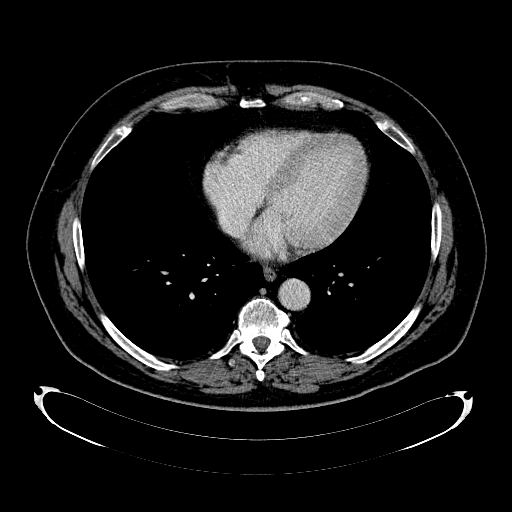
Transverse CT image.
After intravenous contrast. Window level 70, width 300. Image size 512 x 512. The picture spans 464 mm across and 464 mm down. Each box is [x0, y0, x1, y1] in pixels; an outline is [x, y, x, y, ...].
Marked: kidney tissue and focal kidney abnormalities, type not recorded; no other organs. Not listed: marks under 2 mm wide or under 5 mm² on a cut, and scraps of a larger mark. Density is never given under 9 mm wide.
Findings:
No kidney is on this slice, which lies roughly 9 cm above the level of the kidneys.